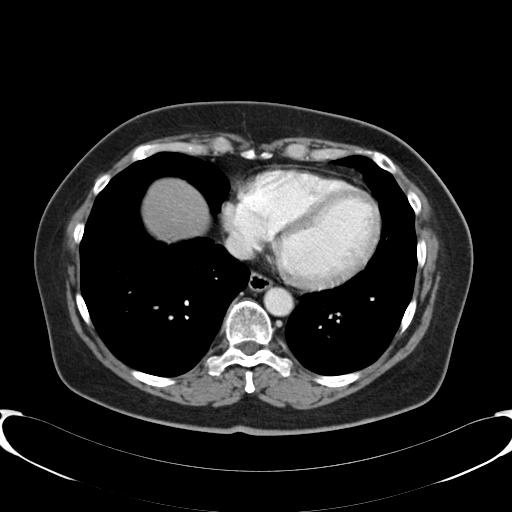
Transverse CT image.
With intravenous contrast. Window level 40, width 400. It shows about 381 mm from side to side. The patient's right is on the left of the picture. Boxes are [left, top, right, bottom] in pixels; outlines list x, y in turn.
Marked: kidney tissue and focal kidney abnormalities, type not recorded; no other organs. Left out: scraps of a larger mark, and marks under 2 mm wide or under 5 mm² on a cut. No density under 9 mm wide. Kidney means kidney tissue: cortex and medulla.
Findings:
This slice is about 9 cm above the level of the kidneys and shows no kidney.